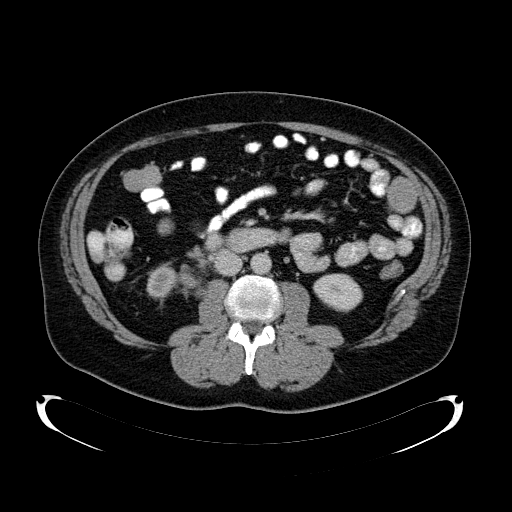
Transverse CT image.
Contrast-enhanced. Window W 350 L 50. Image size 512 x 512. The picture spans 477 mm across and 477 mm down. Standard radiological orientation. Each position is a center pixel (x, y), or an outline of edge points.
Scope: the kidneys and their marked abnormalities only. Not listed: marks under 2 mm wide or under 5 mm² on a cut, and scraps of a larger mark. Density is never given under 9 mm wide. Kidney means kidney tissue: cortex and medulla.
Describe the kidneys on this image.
Right kidney tissue: outline (163, 265) (172, 267) (178, 273) (181, 272) (180, 275) (183, 280) (182, 283) (183, 286) (179, 285) (166, 298) (158, 299) (149, 293) (148, 280) (150, 274) (155, 269), at the level of its lower third. Left kidney tissue: outline (330, 274) (345, 274) (344, 275) (349, 277) (357, 286) (360, 293) (360, 301) (353, 308) (347, 310) (335, 308) (327, 304) (317, 295) (315, 291) (316, 284) (321, 278) (329, 276), cut through its lower third.
Abnormality of the right kidney, medial part, 22 x 14 mm, at center (189, 276); attenuation near 30 HU.
The left kidney shows no marked abnormality here.